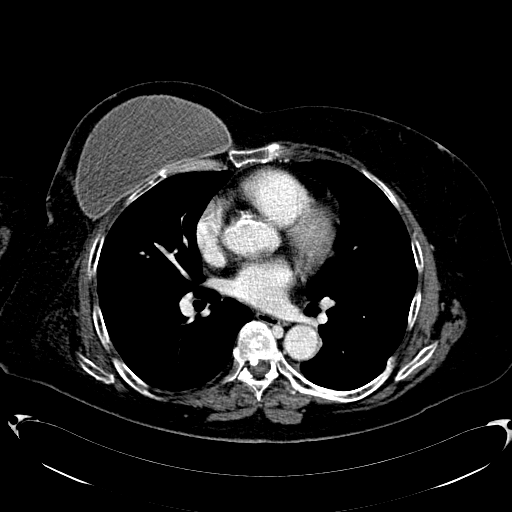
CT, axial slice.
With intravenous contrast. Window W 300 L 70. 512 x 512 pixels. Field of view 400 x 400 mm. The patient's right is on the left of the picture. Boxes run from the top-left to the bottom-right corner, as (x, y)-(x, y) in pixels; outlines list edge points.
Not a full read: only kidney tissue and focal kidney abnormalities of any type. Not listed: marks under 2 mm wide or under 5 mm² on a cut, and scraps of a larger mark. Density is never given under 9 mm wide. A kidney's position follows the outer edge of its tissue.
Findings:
The slice lies above the level of the kidneys, by about 13 cm; no kidney tissue is cut.